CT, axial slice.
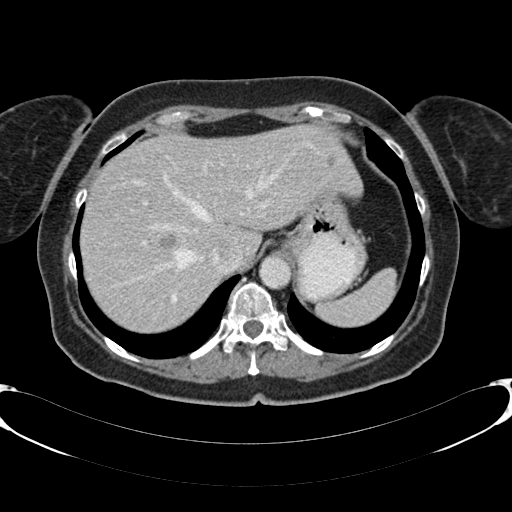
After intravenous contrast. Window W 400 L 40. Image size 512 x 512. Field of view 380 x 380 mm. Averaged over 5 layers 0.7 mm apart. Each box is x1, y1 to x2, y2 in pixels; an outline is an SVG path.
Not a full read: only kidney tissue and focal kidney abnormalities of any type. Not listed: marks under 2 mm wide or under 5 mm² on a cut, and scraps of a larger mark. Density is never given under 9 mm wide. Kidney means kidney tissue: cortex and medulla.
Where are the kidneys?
The slice lies above the level of the kidney, by roughly 4 cm; no kidney tissue is cut.
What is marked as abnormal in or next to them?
None.